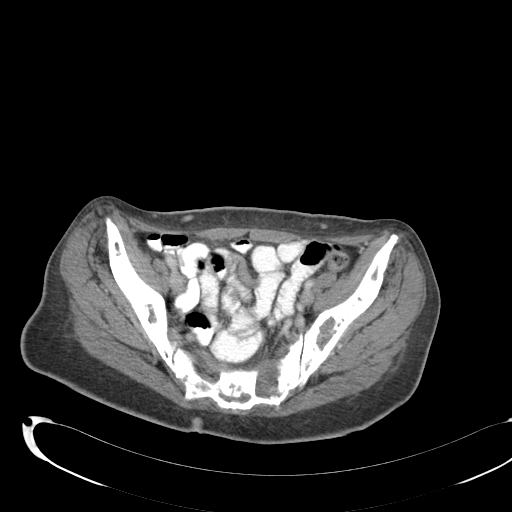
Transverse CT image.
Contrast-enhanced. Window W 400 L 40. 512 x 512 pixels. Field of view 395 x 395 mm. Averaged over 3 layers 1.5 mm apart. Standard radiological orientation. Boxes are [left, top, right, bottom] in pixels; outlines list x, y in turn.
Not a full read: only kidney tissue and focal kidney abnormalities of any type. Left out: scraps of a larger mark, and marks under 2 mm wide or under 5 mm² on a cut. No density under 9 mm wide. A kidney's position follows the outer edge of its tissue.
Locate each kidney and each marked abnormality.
This slice is roughly 8 cm below the level of the kidneys and shows no kidney.